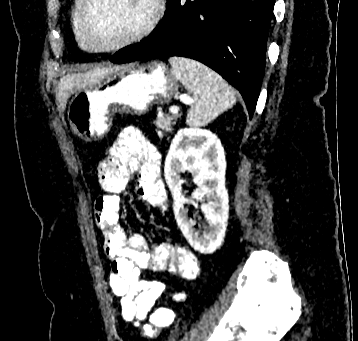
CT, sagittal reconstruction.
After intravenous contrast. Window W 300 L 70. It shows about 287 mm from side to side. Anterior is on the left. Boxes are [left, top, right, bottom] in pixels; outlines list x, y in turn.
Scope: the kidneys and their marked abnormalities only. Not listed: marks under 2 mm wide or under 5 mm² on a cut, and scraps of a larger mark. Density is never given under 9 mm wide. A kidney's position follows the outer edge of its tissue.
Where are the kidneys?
The left renal parenchyma is at [162, 126, 231, 256].
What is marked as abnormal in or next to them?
The left kidney shows no marked abnormality here.